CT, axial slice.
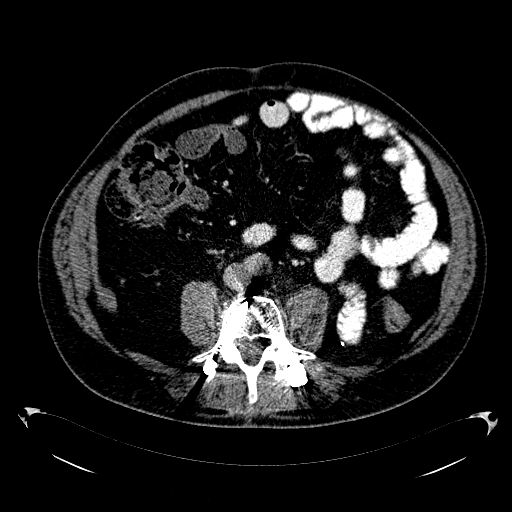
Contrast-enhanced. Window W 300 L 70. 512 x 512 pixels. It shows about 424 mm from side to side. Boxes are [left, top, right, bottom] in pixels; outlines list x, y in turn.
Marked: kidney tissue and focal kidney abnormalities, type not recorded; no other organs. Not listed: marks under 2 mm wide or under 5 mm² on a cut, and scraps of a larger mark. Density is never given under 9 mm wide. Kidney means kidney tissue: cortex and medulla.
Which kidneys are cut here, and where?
The slice lies below the level of the kidney, by less than 3 cm; no kidney tissue is cut.
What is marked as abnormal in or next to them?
None.